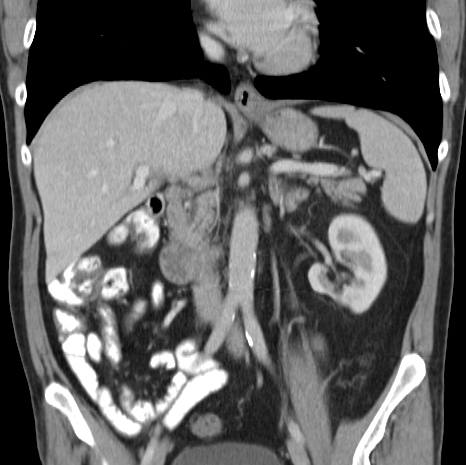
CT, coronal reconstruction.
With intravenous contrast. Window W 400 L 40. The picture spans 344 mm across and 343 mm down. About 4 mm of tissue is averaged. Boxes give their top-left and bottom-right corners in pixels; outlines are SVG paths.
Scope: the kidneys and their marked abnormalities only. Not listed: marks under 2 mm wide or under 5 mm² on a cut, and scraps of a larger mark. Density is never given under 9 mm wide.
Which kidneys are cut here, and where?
No right kidney on this image. Left kidney x1=306 y1=212 x2=389 y2=316.
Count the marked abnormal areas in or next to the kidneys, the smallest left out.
One.
Left renal focal abnormality, at x1=333 y1=289 x2=342 y2=296; seen only at its margin on this cut.